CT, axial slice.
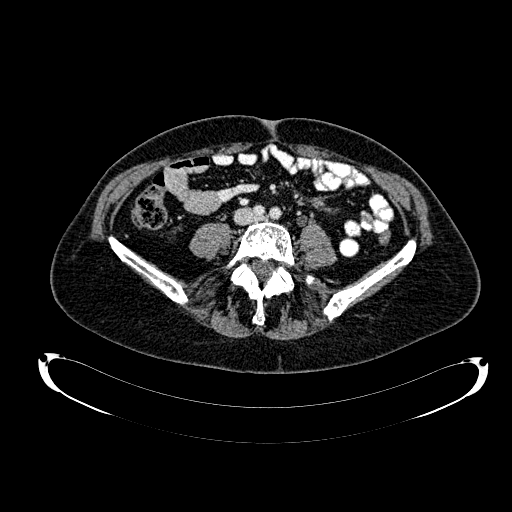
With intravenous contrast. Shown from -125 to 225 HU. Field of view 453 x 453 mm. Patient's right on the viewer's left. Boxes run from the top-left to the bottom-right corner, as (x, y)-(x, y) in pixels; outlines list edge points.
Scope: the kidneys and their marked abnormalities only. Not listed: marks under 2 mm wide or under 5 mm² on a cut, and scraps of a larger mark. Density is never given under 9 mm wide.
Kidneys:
This slice is less than 3 cm below the level of the kidneys and shows no kidney.